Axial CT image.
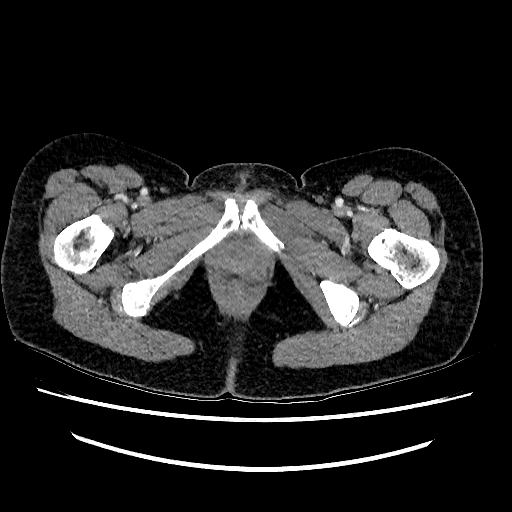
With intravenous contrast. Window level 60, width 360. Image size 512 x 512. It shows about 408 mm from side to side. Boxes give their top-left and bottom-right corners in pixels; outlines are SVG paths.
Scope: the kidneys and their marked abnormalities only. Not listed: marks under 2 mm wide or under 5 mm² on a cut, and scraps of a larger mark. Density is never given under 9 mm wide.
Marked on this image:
The slice lies below the level of the kidneys, by roughly 23 cm; no kidney tissue is cut.